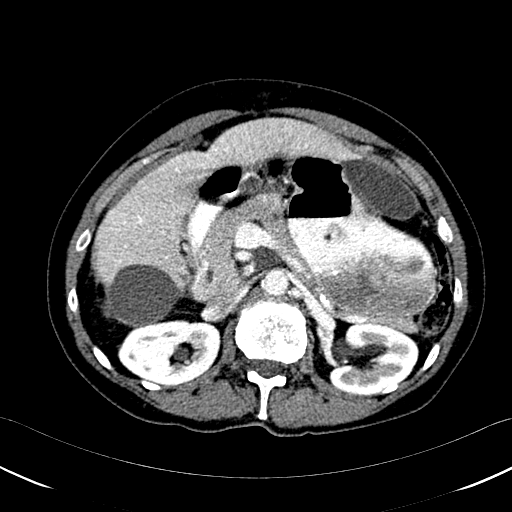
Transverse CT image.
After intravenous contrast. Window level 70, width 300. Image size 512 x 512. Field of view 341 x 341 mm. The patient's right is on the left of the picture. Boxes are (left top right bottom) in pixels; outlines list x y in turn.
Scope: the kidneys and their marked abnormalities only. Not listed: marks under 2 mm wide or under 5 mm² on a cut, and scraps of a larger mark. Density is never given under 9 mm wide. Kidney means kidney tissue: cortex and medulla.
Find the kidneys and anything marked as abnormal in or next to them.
Right kidney (119 320 222 387). The left renal parenchyma is at (328 322 420 396), cut through its middle third.
No focal abnormality is recorded in either kidney on this cut.